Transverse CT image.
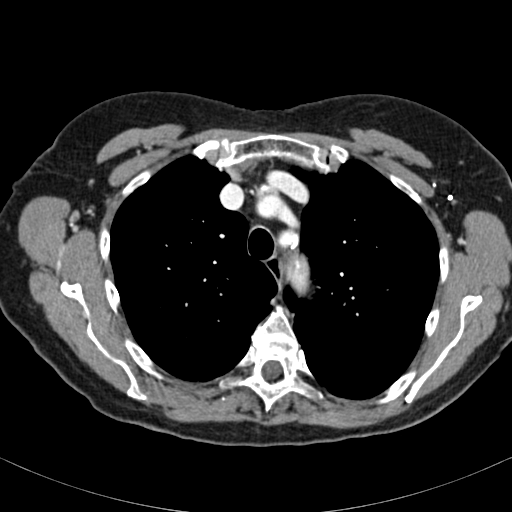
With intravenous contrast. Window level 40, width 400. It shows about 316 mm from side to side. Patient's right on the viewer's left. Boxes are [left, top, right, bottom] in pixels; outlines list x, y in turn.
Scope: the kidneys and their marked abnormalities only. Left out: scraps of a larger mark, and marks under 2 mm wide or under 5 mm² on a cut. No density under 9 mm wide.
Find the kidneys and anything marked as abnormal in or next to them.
The slice lies above the level of the kidneys, by about 14 cm; no kidney tissue is cut.